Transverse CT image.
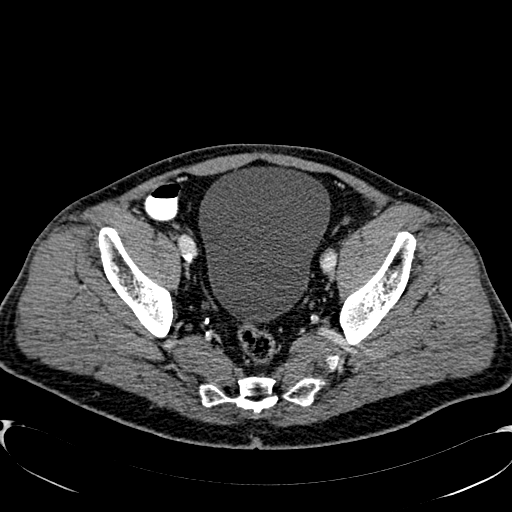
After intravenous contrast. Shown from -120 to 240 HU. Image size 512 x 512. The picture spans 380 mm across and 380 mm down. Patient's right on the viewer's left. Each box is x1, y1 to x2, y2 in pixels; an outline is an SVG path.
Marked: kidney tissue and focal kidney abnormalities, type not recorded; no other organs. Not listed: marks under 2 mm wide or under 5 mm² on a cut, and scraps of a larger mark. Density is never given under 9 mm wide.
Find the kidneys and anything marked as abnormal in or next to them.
No kidney is on this slice, which lies roughly 13 cm below the level of the kidney.